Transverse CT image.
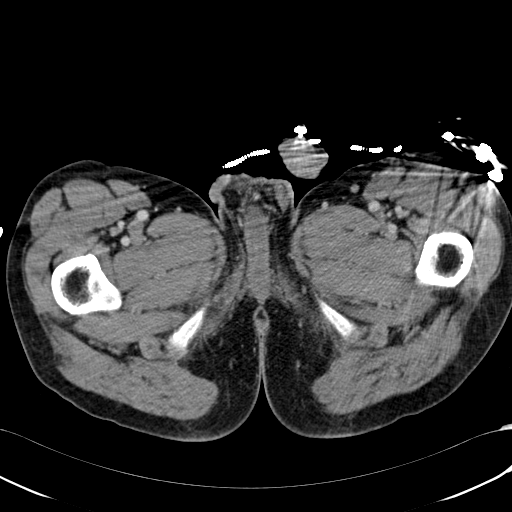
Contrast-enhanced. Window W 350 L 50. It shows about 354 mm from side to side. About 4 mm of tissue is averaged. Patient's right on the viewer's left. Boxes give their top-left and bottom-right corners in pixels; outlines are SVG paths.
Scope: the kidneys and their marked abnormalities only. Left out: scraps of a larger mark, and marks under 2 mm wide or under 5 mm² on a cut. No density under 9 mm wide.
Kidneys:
No kidney is on this slice, which lies roughly 24 cm below the level of the kidneys.